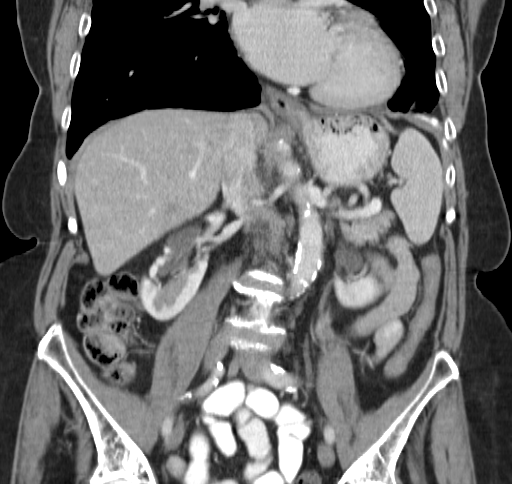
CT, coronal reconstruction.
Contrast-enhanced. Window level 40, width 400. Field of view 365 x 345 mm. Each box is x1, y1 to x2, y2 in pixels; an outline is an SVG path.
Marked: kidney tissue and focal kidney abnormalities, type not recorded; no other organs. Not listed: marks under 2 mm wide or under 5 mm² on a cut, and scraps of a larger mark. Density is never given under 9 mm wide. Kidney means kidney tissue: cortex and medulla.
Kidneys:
The right renal parenchyma is at x1=138 y1=255 x2=209 y2=324. The left renal parenchyma is at x1=332 y1=273 x2=382 y2=311.
No focal abnormality is marked in either kidney on this image.